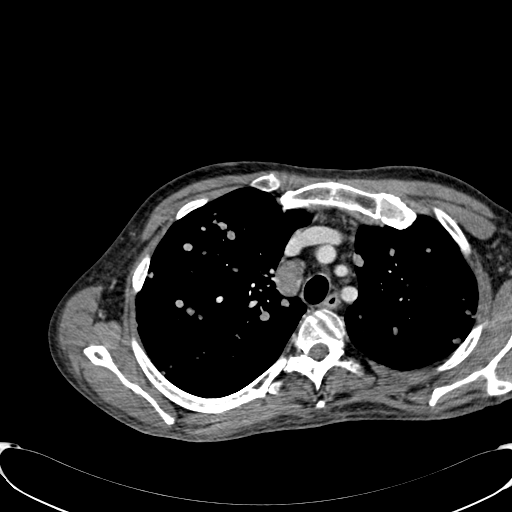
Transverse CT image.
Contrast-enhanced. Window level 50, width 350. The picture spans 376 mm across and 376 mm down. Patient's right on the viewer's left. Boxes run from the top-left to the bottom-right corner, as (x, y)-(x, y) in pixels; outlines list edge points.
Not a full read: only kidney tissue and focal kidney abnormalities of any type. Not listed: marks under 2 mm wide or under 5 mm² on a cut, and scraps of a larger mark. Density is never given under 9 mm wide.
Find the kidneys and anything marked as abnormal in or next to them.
This slice is roughly 20 cm above the level of the kidneys and shows no kidney.